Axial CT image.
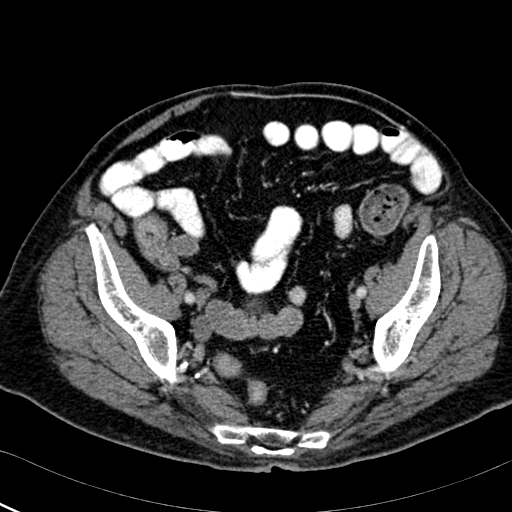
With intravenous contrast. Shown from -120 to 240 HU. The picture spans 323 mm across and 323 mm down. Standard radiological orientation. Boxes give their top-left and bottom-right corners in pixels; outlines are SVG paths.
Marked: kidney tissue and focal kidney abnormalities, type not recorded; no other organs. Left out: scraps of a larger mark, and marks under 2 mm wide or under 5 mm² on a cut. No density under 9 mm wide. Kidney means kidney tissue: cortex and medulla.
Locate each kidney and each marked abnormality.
This slice is about 10 cm below the level of the kidneys and shows no kidney.